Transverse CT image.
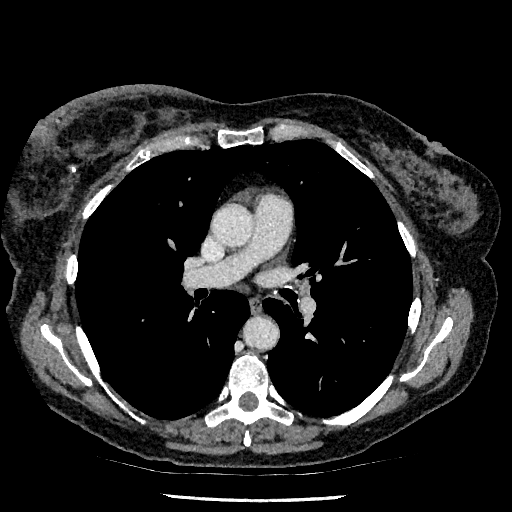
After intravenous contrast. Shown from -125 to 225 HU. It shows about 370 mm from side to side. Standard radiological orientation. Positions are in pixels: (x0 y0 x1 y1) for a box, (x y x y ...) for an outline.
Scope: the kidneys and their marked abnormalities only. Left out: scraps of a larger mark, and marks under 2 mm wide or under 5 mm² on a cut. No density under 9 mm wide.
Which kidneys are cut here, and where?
This slice is about 15 cm above the level of the kidneys and shows no kidney.
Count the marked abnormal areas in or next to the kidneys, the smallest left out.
None.